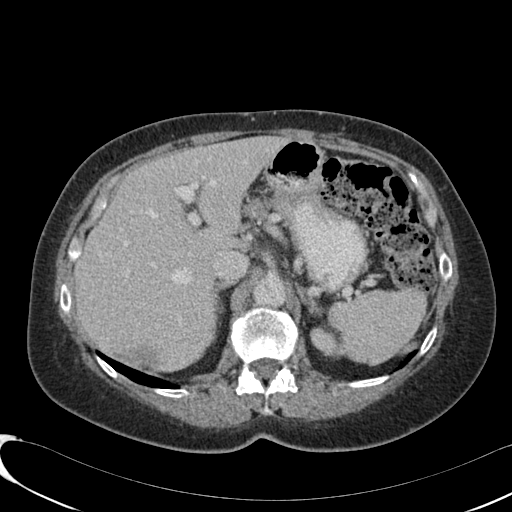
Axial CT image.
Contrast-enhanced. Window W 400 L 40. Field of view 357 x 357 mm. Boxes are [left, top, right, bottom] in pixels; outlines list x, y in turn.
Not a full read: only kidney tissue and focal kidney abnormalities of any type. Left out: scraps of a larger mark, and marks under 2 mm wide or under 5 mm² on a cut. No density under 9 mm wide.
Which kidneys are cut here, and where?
Right kidney tissue: [204, 332, 217, 350]. Left kidney tissue: outline [321, 327, 340, 344, 342, 349, 341, 356, 339, 357, 326, 356, 322, 351, 318, 350, 314, 346, 313, 342, 311, 341, 311, 331, 314, 328, 317, 329]; the slice crosses its upper pole.
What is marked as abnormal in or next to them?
No focal abnormality is marked in either kidney on this image.